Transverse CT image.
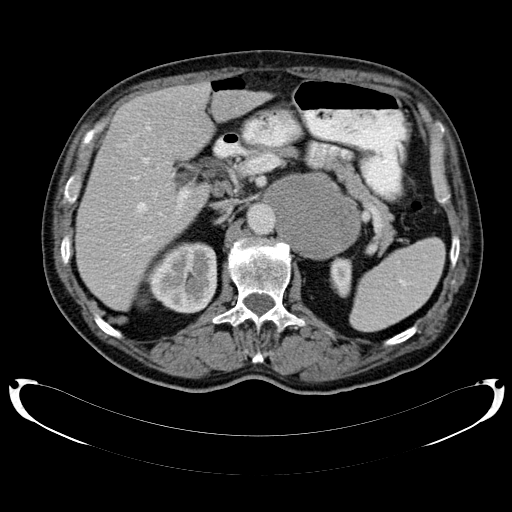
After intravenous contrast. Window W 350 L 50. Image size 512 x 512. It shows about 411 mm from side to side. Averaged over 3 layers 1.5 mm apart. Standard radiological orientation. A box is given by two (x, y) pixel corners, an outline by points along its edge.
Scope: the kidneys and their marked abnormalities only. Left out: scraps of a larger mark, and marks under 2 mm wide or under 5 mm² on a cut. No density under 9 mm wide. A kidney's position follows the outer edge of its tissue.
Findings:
Right kidney (148, 241)-(219, 315). Left kidney tissue: (329, 256)-(354, 300); the slice crosses its upper third.
| Finding and side | Description | Size on this cut | Attenuation | Position |
|---|---|---|---|---|
| focal abnormality, right kidney | seen only at its margin on this cut | - | - | (135, 293)-(151, 308) |
No focal abnormality is marked in the left kidney on this image.